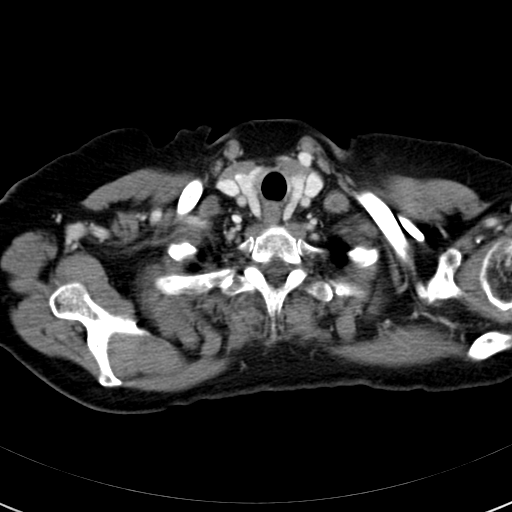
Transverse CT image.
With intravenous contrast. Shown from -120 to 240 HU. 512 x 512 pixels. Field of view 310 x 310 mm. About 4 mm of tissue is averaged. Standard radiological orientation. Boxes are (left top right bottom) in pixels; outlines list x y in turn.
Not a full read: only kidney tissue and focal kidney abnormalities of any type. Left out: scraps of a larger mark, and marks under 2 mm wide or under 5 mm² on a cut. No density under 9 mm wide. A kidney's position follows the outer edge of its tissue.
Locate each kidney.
The slice lies above the level of the kidneys, by roughly 24 cm; no kidney tissue is cut.
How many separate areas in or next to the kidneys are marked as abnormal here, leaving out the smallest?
None.